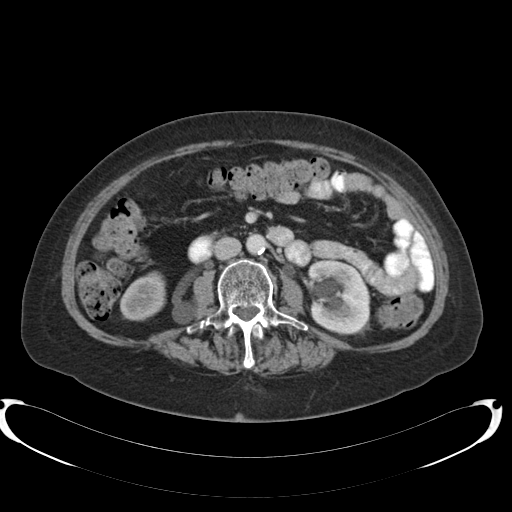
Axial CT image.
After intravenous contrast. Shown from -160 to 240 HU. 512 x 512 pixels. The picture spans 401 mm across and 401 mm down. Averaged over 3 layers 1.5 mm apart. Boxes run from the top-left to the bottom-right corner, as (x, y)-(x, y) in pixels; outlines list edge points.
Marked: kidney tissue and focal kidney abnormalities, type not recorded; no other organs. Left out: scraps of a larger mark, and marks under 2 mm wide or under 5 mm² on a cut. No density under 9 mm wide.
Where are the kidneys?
The right renal parenchyma is at (119, 271)-(167, 321); the slice crosses its lower pole. The left renal parenchyma is at (307, 258)-(371, 335).
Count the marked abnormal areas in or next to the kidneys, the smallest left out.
None.
No focal abnormality is marked in either kidney on this image.